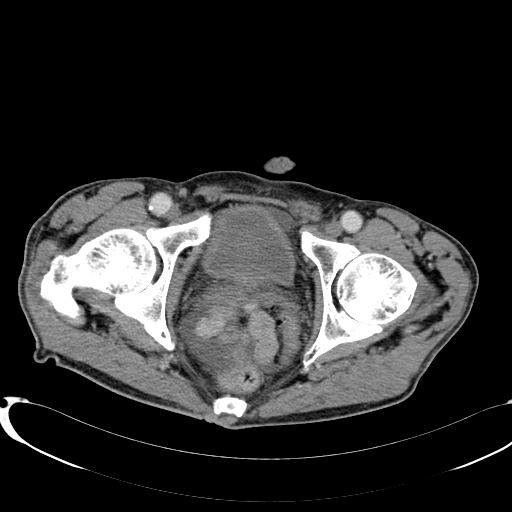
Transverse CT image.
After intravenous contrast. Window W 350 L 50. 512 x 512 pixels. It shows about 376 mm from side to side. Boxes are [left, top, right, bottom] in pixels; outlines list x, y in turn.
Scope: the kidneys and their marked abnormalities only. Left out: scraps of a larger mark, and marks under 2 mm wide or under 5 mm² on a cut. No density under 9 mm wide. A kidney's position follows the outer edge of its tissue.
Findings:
No kidney is on this slice, which lies roughly 19 cm below the level of the kidneys.